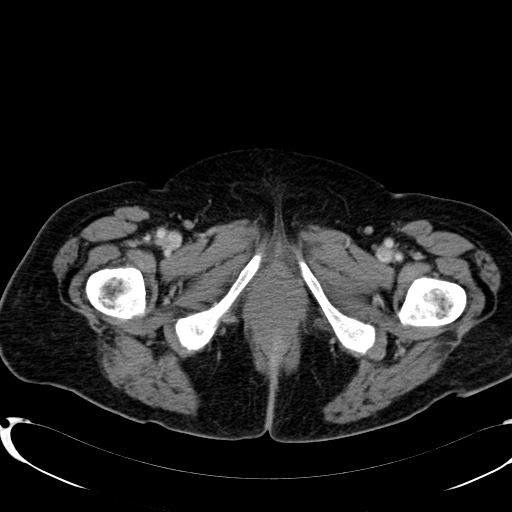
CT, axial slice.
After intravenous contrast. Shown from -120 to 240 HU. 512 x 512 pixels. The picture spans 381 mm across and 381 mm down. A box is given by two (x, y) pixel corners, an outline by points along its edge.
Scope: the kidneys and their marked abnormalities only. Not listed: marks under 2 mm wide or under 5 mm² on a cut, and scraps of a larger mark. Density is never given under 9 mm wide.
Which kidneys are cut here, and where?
No kidney is on this slice, which lies about 20 cm below the level of the kidneys.
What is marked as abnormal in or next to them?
None.